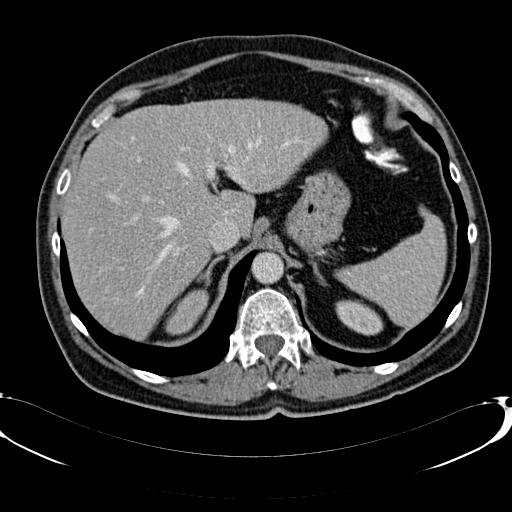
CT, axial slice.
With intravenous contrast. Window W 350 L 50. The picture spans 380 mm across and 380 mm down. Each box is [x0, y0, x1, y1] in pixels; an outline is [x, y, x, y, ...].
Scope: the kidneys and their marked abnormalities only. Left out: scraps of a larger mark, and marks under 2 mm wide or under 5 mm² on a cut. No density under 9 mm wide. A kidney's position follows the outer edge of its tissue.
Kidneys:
Right kidney tissue: outline [195, 289, 202, 289, 207, 294, 206, 307, 197, 323, 191, 330, 184, 334, 174, 334, 169, 332, 166, 327, 166, 323, 170, 314, 185, 295], cut through its upper pole. Left kidney tissue: outline [342, 300, 349, 300, 350, 302, 358, 302, 361, 303, 362, 305, 369, 307, 374, 313, 379, 315, 381, 321, 383, 322, 383, 329, 379, 333, 369, 335, 358, 333, 357, 331, 350, 329, 344, 323, 342, 323, 337, 314, 337, 303, 341, 302]; the slice crosses its upper pole.
No focal abnormality is recorded in either kidney on this cut.